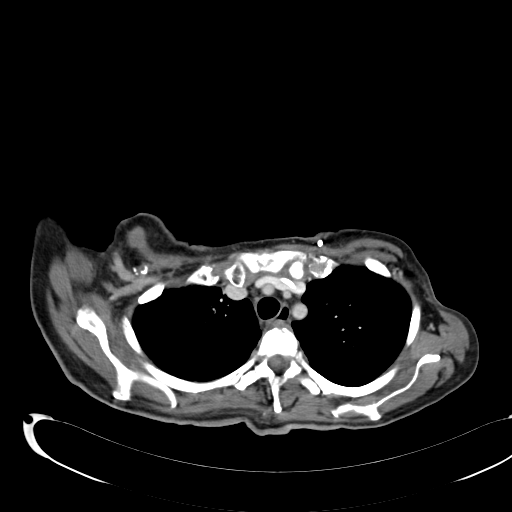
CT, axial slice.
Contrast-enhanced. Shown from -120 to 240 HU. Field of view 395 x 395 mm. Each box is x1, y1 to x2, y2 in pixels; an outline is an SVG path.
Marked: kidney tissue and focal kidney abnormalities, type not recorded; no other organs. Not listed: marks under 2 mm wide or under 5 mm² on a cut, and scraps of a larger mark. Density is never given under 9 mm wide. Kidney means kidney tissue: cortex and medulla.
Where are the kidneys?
The slice lies above the level of the kidneys, by about 17 cm; no kidney tissue is cut.
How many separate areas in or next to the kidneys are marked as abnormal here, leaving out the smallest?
None.